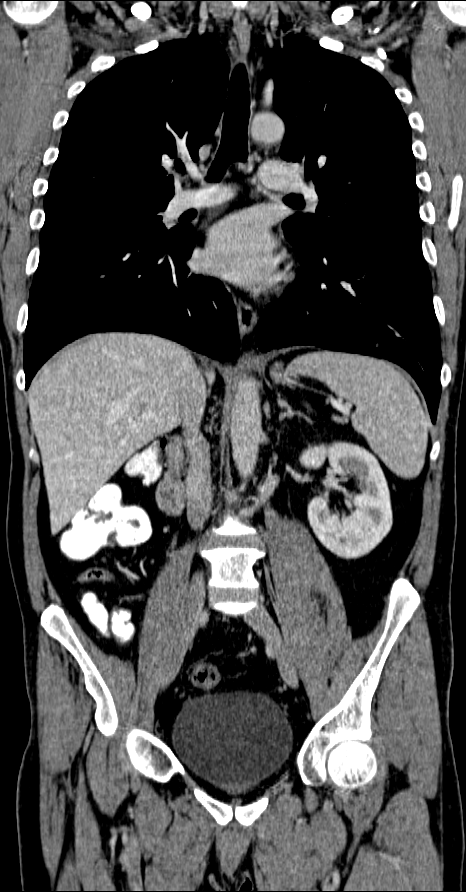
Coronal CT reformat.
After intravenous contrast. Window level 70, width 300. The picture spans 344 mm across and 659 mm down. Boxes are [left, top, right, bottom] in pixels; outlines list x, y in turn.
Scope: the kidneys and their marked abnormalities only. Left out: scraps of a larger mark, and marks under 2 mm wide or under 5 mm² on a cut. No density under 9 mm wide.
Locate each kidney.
The right kidney is absent. Left kidney tissue: [298, 441, 395, 563].
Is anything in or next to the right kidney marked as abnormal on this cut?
No.
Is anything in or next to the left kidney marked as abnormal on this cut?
No. The left kidney shows no marked lesion here.